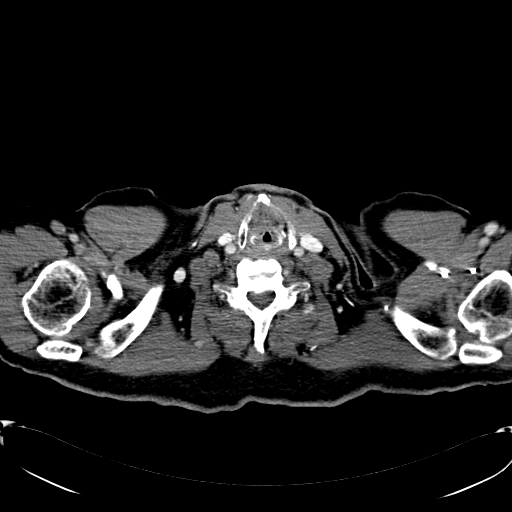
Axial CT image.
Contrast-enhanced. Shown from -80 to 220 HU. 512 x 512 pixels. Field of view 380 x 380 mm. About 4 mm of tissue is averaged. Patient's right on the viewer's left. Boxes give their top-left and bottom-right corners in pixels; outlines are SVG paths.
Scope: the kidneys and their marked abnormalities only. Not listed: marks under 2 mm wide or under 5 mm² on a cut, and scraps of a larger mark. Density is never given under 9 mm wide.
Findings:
This slice is about 29 cm above the level of the kidney and shows no kidney.